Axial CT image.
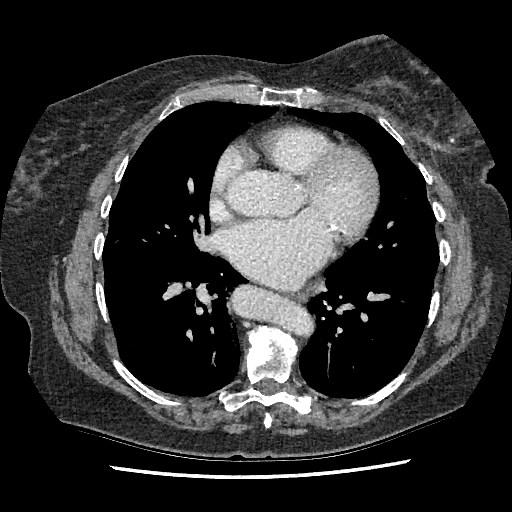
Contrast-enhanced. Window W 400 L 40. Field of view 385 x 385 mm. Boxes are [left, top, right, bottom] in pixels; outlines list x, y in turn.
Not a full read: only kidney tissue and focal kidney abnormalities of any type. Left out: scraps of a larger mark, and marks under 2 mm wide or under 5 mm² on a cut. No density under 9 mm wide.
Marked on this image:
The slice lies above the level of the kidneys, by roughly 6 cm; no kidney tissue is cut.